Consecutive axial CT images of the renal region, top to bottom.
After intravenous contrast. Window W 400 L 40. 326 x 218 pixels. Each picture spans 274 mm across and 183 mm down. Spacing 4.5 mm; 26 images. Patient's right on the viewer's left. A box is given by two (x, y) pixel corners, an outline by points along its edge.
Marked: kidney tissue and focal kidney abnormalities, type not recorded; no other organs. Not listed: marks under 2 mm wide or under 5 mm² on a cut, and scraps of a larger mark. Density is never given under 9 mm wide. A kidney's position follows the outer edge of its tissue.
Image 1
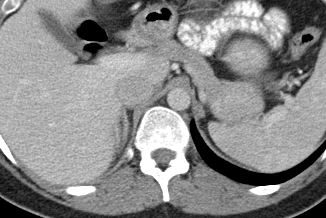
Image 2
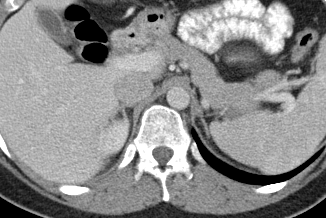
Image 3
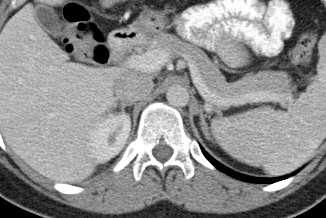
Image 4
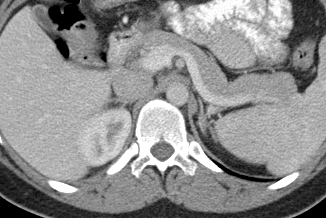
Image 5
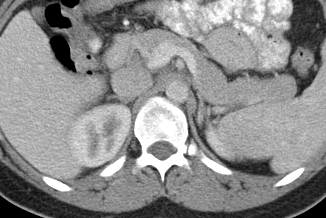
Right kidney: first seen on image 2. Left kidney: first seen on image 5. Image 2: right kidney (97, 118)-(130, 157). Images 1 to 5: no lesion recorded.
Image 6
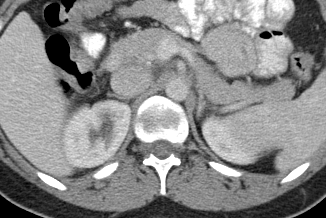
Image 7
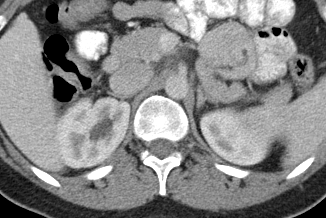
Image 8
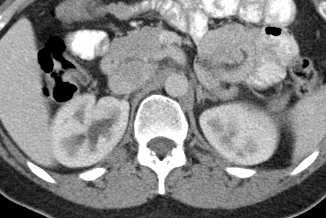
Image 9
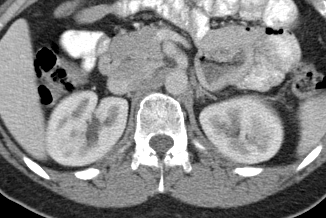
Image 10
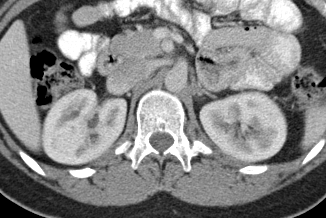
Image 7: right kidney (55, 96)-(132, 170) and left kidney (199, 110)-(269, 168). No lesion is marked on images 6 to 10.
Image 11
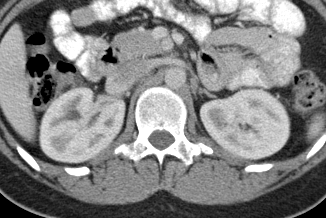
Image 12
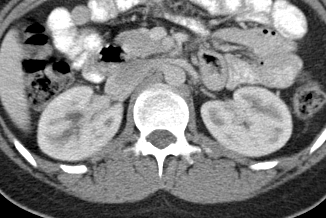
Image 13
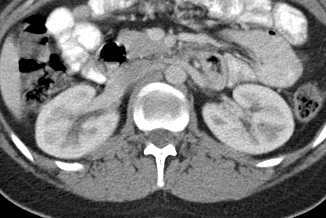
Image 13: right kidney (34, 82)-(122, 160) and left kidney (200, 82)-(295, 157). Images 11 to 13: no lesion recorded.
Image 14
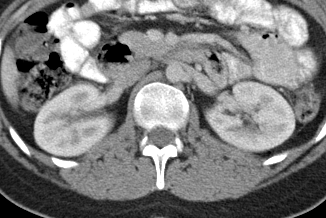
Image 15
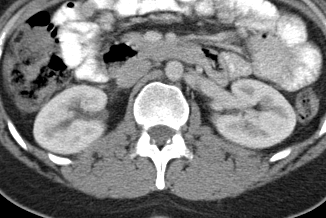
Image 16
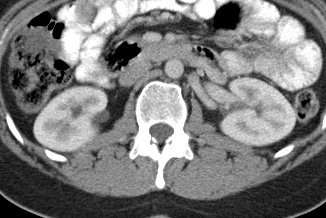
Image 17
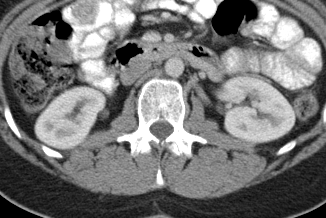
Image 15: right kidney (31, 82)-(108, 157) and left kidney (209, 78)-(298, 151). Images 14 to 17: no lesion recorded.
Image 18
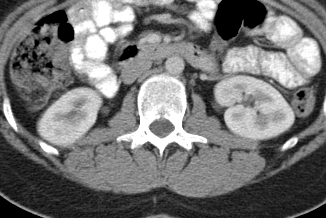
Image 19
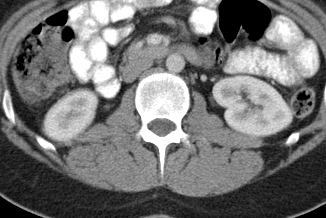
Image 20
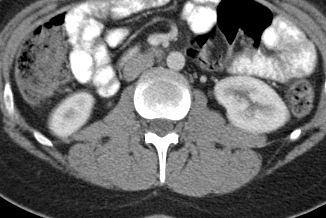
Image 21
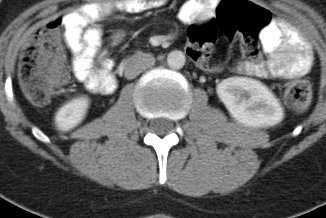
Image 19: right kidney (43, 87)-(100, 146) and left kidney (212, 74)-(294, 139). Images 18 to 21: no lesion recorded.
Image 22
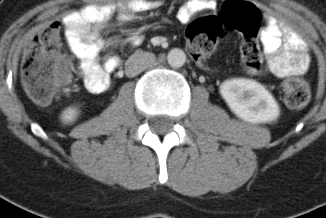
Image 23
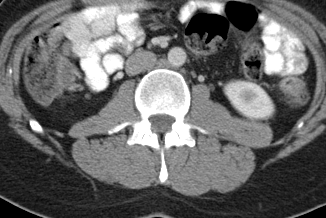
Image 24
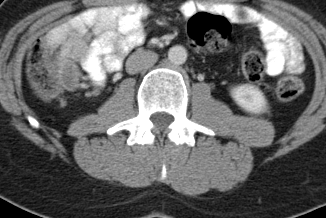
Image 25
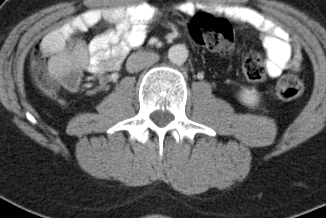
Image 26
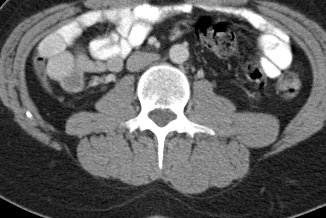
On image 24, left kidney (228, 81)-(270, 117). Images 22 to 26: no lesion recorded. Right kidney: last seen on image 22. The left kidney ends on image 25.
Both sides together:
Right kidney: about 11 cm long, about 190 mL of kidney tissue, no marked lesions.
The left kidney measures about 11 cm from pole to pole (tissue volume about 190 mL), with no marked lesions.